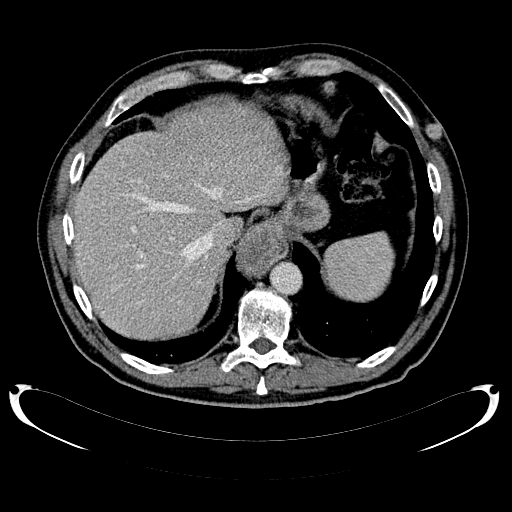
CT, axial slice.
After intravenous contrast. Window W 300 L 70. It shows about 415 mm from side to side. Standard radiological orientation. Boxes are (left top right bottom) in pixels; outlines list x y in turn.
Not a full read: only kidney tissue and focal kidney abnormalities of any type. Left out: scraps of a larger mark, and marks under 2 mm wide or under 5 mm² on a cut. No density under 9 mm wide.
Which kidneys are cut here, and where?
No kidney is on this slice, which lies about 5 cm above the level of the kidneys.
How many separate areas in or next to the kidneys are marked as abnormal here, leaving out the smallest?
None.